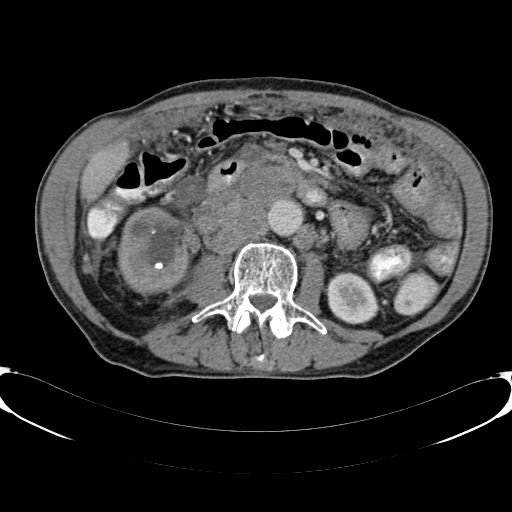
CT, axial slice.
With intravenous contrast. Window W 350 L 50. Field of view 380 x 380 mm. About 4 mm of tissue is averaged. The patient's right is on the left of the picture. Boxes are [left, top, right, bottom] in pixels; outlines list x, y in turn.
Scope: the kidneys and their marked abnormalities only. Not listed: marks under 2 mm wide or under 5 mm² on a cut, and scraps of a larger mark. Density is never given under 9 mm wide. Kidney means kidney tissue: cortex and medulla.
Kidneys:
Right kidney tissue: outline [147, 207, 158, 207, 165, 214, 176, 220, 176, 224, 173, 227, 160, 227, 158, 229, 158, 233, 156, 234, 156, 236, 146, 242, 147, 245, 144, 249, 144, 255, 150, 261, 152, 270, 157, 271, 159, 264, 163, 264, 164, 267, 166, 264, 166, 261, 170, 258, 171, 253, 174, 250, 175, 244, 185, 247, 187, 254, 189, 256, 189, 265, 187, 266, 186, 274, 181, 282, 163, 291, 139, 290, 134, 284, 129, 282, 127, 277, 121, 271, 120, 267, 120, 245, 121, 241, 123, 240, 125, 226, 127, 225, 129, 218, 133, 214, 138, 212, 140, 209, 146, 209]. Left kidney tissue: outline [344, 272, 350, 272, 351, 274, 360, 276, 371, 286, 373, 293, 376, 296, 379, 310, 377, 311, 375, 317, 370, 319, 369, 321, 362, 323, 349, 323, 342, 321, 331, 311, 329, 305, 329, 297, 327, 296, 327, 287, 329, 286, 331, 279, 337, 275, 343, 274], at the level of its lower pole.
The left kidney shows no marked focal lesion here.